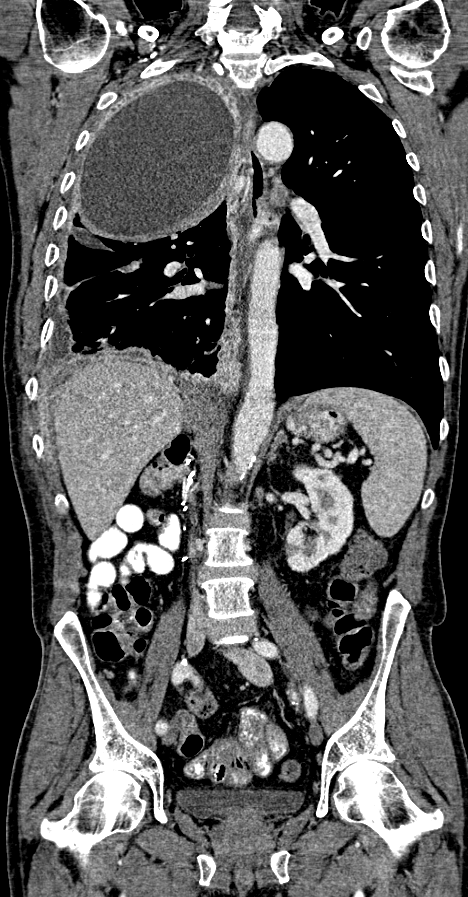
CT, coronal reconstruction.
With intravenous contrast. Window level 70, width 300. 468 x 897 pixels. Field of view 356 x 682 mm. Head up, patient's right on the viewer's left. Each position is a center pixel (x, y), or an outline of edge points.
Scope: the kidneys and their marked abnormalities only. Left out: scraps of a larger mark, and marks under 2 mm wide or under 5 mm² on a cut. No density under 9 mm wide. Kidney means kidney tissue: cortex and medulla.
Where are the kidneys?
The right kidney is not seen on this cut. Left kidney tissue: outline (299, 466) (310, 468) (327, 468) (342, 480) (342, 482) (347, 487) (354, 498) (353, 530) (342, 547) (342, 549) (336, 554) (325, 559) (318, 566) (308, 572) (293, 571) (289, 567) (288, 561) (286, 559) (286, 556) (294, 555) (298, 549) (298, 548) (295, 545) (286, 543) (286, 537) (289, 531) (297, 525) (300, 525) (302, 527) (302, 530) (306, 534) (313, 534) (313, 524) (318, 521) (313, 512) (312, 506) (309, 501) (310, 498) (304, 485) (293, 476) (293, 471) (296, 467).
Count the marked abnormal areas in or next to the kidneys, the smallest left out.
Two.
The left kidney has an abnormality of 11 by 10 mm, medial lower pole, at center (291, 549); mean about 80 HU, hypodense to the adjacent parenchyma (145 HU).
Abnormality of the left kidney, at center (321, 478); smaller than 5 mm in this plane.